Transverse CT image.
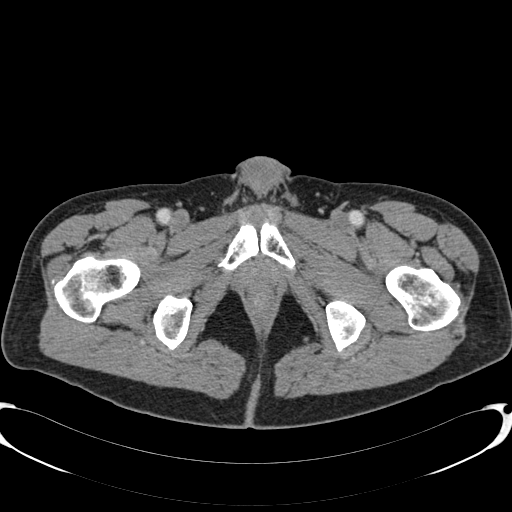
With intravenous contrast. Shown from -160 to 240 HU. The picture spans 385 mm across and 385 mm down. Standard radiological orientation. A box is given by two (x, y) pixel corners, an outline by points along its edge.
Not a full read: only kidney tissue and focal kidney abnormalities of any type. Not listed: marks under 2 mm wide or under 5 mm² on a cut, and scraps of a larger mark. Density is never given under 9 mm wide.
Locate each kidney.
The slice lies below the level of the kidneys, by roughly 19 cm; no kidney tissue is cut.
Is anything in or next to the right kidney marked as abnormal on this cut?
No.
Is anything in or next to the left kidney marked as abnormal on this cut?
No.